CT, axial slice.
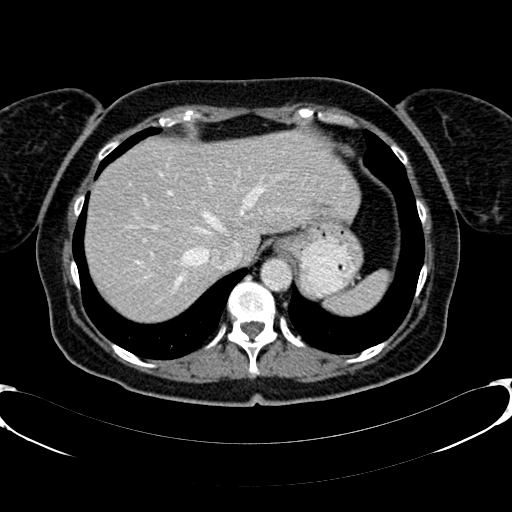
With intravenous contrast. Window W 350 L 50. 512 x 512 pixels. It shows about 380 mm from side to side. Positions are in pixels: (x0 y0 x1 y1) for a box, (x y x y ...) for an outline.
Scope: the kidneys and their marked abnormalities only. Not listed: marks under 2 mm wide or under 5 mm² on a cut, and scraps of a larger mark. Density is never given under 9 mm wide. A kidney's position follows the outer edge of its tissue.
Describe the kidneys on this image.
No kidney is on this slice, which lies about 5 cm above the level of the kidney.